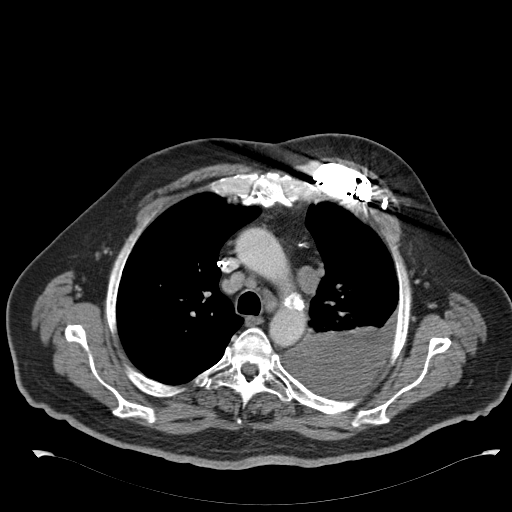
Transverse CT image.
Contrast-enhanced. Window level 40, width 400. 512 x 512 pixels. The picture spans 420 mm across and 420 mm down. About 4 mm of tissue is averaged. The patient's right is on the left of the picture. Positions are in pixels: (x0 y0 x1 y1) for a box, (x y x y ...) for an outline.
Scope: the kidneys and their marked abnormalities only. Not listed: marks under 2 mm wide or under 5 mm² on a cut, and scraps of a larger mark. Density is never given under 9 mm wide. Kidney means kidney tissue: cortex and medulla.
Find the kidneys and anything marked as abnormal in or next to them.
The slice lies above the level of the kidneys, by roughly 20 cm; no kidney tissue is cut.